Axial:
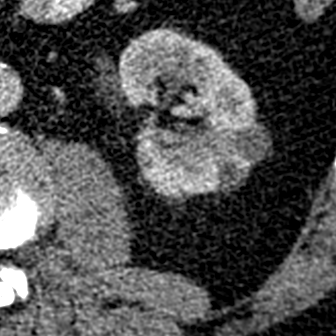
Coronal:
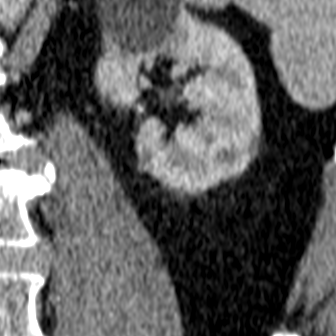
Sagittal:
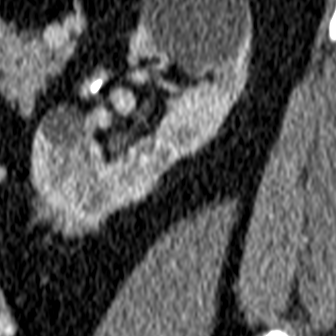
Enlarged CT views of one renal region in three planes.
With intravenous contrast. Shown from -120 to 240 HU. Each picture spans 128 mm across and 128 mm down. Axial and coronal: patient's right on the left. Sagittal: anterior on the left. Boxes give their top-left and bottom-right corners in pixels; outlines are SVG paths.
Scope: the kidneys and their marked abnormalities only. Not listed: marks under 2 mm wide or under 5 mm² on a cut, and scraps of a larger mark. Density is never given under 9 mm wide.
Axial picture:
Left kidney tissue: outline M155 29H165L187 36L213 50L242 81V83L248 89L256 107V123L241 126L234 135V149L236 153L245 160H254L255 163L250 168H246L231 158H222L218 162L216 168V180L218 183V189L217 191L207 195H199L197 197H189L187 199H173L154 191L148 185L142 174V167L149 169L154 165V160L151 157L142 161L140 156V138L148 130H154L166 140H175L185 134L193 132L199 126L203 118V110L201 108V104L193 98L189 84L182 77H161L150 92V96L143 101H134L130 99L126 93L119 78V59L123 51L134 40L145 35L146 32L153 31Z.
| Finding | Site and notes | Size | Density | Location |
|---|---|---|---|---|
| abnormality, left kidney | posteromedial part | 0.5 x 0.4 cm | - | x1=140 y1=155 x2=156 y2=171 |
| abnormality, left kidney | anterior part | 0.6 x 0.5 cm | - | x1=171 y1=46 x2=191 y2=62 |
| abnormality, left kidney | - | 1.4 x 1.3 cm | average density 20 HU, lower than the kidney tissue beside it (about 95 HU) | outline M221 158H232L239 164L248 169V177L246 179V183L244 185H242L238 191H234L230 195H224L222 192L220 193L218 191V184L216 181L217 174L216 167L218 161Z |
| abnormality, left kidney | - | 0.7 x 0.6 cm | - | x1=220 y1=95 x2=242 y2=113 |
| abnormality, left kidney | lateral part | 1.6 x 1.5 cm | about 25 HU inside, lower than the kidney tissue beside it (about 100 HU) | outline M246 124H258L261 126H265L269 130L271 133V145L273 147V154L271 156L263 158L258 162L253 160H244L236 154L234 150V134L240 126Z |
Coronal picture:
Left kidney tissue: outline M181 3L191 7L201 17L224 30L245 54L252 70L255 82V90L258 93L261 107V136L252 137L247 145L248 149L254 157L252 161L241 171L231 176L227 180L206 191L198 192L193 196H189L183 192L172 190L157 182L151 176L144 167V163H149L153 160L154 157L152 150L150 148L141 149L139 136L141 128L147 120L158 122L162 128L165 138H171L183 129L195 114L194 110L187 100V85L198 75L200 71L192 65H183L165 61L159 57H153L146 63L141 71L139 81L141 91L139 95V102L133 108H116L110 101L104 99L100 95L99 90L96 87V76L101 62L103 40L105 37H108L118 49L128 54H142L152 51L163 45L178 31L181 21Z.
| Finding | Site and notes | Size | Density | Location |
|---|---|---|---|---|
| abnormality, left kidney | partly outside the picture | - | - | outline M97 0H176L181 6V22L179 31L166 44L151 52L144 54L123 53L111 43L105 33L103 21L94 8Z |
| abnormality, left kidney | medial part | 0.6 x 0.5 cm | - | x1=140 y1=145 x2=156 y2=165 |
| abnormality, left kidney | - | 0.6 x 0.6 cm | - | x1=200 y1=130 x2=219 y2=149 |
| abnormality, left kidney | only its edge is cut here | - | - | outline M230 144L237 145L241 147L242 149V153L239 158V162L233 169L230 168V166L228 164L222 162L218 158L222 149L225 146Z |
| abnormality, left kidney | - | 0.7 x 0.6 cm | - | x1=244 y1=134 x2=263 y2=156 |
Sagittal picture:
Left kidney tissue: in two parts, outline M246 43L250 45L244 87L241 95L236 99L226 114L222 125L214 135L196 151L175 163L164 172L159 177L153 188L142 199L107 216L94 229L80 230L73 234H65L40 212V201L31 175V155L35 134L38 132L44 139L55 147H84L89 141H92V150L99 153L97 157L99 162L111 167L121 163L140 149L144 147H154L156 145L159 129L167 113L170 100L177 89L185 88L194 79L201 77L207 71L210 65L220 64L223 61L228 60Z and x1=132 y1=22 x2=174 y2=66.
| Finding | Site and notes | Size | Density | Location |
|---|---|---|---|---|
| abnormality, left kidney | anterior part | 2.0 x 1.6 cm | - | outline M63 104L76 109L81 114L86 125V135L88 139V143L85 147H53L41 137L40 133L42 120L46 113L51 109L57 108Z |
| abnormality, left kidney | lower third | 1.1 x 0.8 cm | - | x1=82 y1=186 x2=113 y2=213 |
| abnormality, left kidney | cut off by the picture's edge | - | - | outline M142 0H247L248 37L246 44L228 61H225L219 65H212L204 75L195 76L171 60L150 39L141 22L140 5Z |
| abnormality, left kidney | posterior middle third | 0.6 x 0.5 cm | - | x1=156 y1=145 x2=172 y2=165 |
The abnormality at x1=140 y1=155 x2=156 y2=171 (axial), x1=140 y1=145 x2=156 y2=165 (coronal) and x1=156 y1=145 x2=172 y2=165 (sagittal) is one and the same: left kidney, posteromedial middle third, under 5 mm on the axial cut.